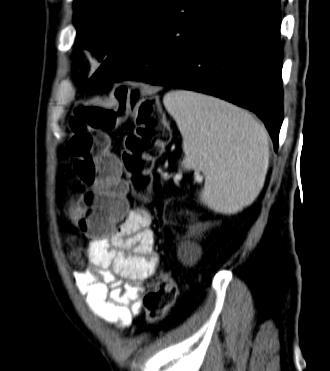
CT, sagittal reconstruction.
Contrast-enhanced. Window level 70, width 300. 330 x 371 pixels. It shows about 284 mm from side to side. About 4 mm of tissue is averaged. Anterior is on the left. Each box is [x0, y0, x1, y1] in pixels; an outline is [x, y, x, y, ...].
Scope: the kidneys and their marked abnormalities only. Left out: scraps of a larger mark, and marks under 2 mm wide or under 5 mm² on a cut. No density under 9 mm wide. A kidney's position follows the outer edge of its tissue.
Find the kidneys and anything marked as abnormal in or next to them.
No left kidney tissue is outlined on this cut, only the lesion.
The left kidney has a lesion of 2.4 x 2.2 cm, at [176, 239, 203, 268]; attenuation near 15 HU, near water density.